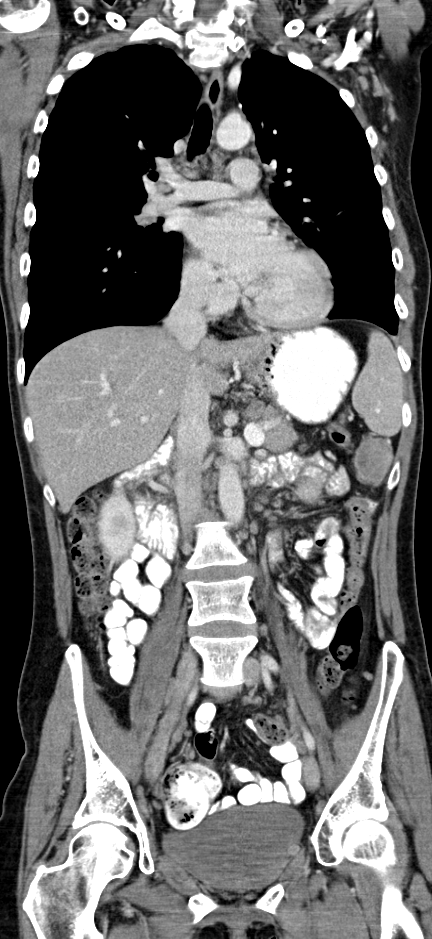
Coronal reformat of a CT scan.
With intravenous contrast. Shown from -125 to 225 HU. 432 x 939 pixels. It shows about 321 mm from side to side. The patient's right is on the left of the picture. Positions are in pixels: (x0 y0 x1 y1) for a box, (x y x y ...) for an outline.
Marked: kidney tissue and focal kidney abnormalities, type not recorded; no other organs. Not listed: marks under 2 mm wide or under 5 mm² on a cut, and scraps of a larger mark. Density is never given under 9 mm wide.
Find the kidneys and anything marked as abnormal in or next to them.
Right kidney tissue: (97 491 138 563). The left kidney is not seen on this cut.
The right kidney shows no marked focal lesion here.